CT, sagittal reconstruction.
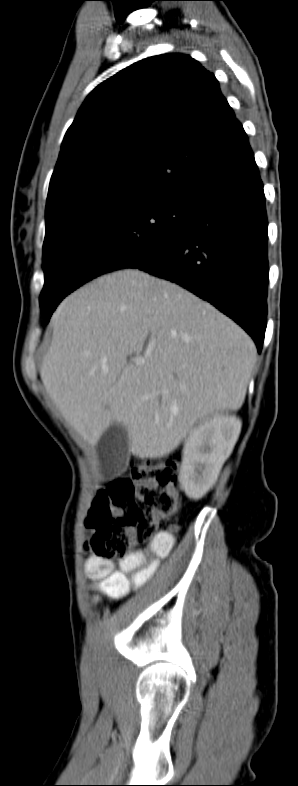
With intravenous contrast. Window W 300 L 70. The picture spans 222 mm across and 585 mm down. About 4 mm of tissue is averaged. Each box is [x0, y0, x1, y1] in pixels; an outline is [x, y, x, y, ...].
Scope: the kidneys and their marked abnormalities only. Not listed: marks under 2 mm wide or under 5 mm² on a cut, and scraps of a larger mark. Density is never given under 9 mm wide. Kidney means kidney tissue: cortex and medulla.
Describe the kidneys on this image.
The right renal parenchyma is at [177, 412, 244, 502].